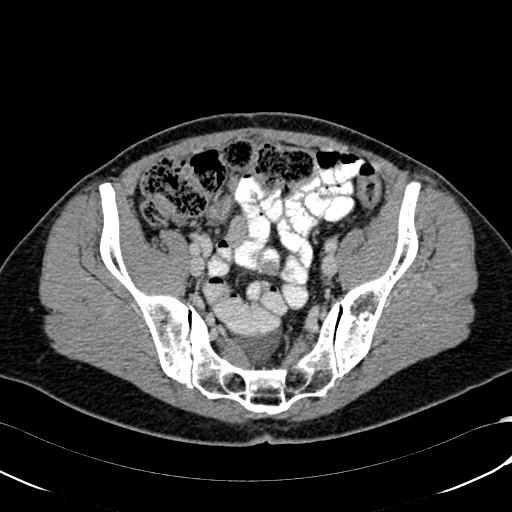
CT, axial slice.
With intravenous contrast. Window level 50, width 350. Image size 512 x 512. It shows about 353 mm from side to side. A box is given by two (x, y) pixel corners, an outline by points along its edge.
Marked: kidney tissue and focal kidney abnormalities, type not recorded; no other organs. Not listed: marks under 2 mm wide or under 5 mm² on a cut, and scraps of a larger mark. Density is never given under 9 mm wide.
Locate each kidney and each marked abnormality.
No kidney is on this slice, which lies about 9 cm below the level of the kidneys.